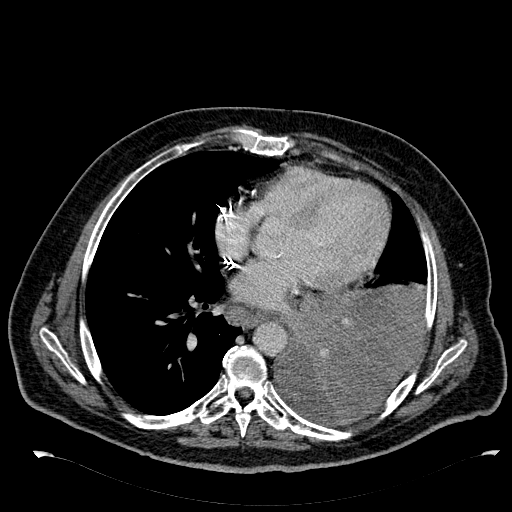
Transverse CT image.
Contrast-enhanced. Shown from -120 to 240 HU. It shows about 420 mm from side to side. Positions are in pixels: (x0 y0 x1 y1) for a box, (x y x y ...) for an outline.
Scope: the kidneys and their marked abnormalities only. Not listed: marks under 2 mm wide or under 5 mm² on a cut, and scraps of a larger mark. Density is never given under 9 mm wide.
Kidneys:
The slice lies above the level of the kidneys, by roughly 13 cm; no kidney tissue is cut.